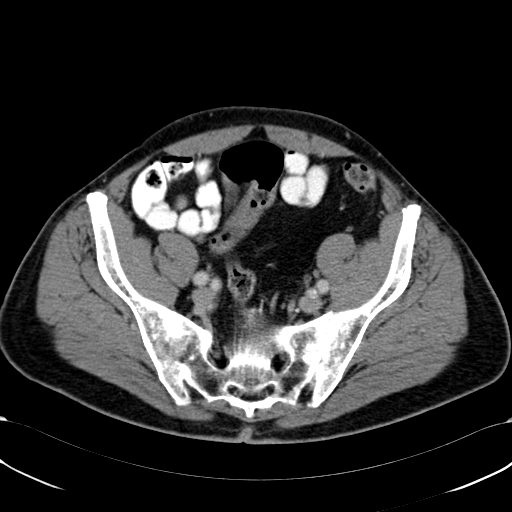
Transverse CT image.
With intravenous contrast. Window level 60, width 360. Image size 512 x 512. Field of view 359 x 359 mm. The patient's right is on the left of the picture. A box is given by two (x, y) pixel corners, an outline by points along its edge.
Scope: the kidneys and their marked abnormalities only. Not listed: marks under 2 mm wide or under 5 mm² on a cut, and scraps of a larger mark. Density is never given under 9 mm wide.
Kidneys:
This slice is about 8 cm below the level of the kidneys and shows no kidney.